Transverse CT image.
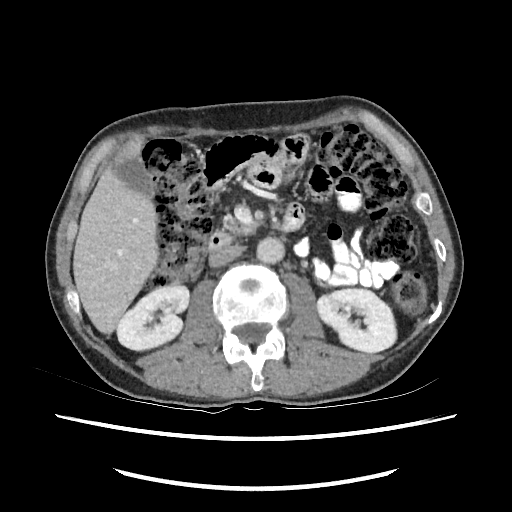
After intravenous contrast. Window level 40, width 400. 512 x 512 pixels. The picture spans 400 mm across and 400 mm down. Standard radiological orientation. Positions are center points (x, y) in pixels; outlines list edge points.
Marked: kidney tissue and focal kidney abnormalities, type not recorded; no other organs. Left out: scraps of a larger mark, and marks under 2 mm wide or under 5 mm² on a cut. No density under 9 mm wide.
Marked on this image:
Right kidney tissue: outline (163, 286) (183, 286) (188, 288) (188, 306) (183, 312) (174, 313) (166, 311) (164, 308) (160, 307) (146, 318) (142, 325) (144, 327) (150, 327) (159, 323) (165, 315) (178, 315) (183, 321) (183, 330) (170, 341) (164, 342) (153, 349) (134, 351) (124, 347) (119, 343) (117, 334) (119, 322) (123, 319) (123, 315) (145, 296) (149, 295) (159, 287). Left kidney tissue: outline (349, 288) (367, 289) (376, 294) (384, 302) (387, 303) (394, 318) (396, 332) (395, 340) (390, 348) (385, 351) (372, 353) (355, 350) (343, 344) (339, 338) (339, 333) (336, 326) (330, 323) (325, 323) (323, 321) (317, 311) (319, 297) (321, 299) (323, 296) (332, 294) (329, 293).
No focal abnormality is marked in either kidney on this image.